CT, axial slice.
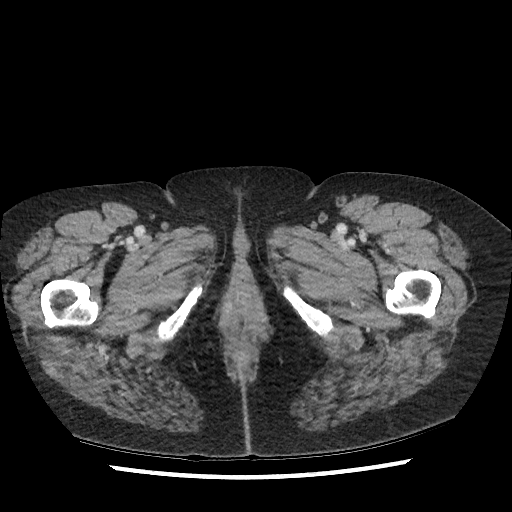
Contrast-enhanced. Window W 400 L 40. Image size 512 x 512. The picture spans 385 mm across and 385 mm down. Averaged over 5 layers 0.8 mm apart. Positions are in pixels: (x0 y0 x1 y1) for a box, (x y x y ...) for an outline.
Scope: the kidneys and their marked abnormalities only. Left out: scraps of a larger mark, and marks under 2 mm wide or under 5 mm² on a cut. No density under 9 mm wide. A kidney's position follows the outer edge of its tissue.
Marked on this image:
The slice lies below the level of the kidneys, by roughly 25 cm; no kidney tissue is cut.